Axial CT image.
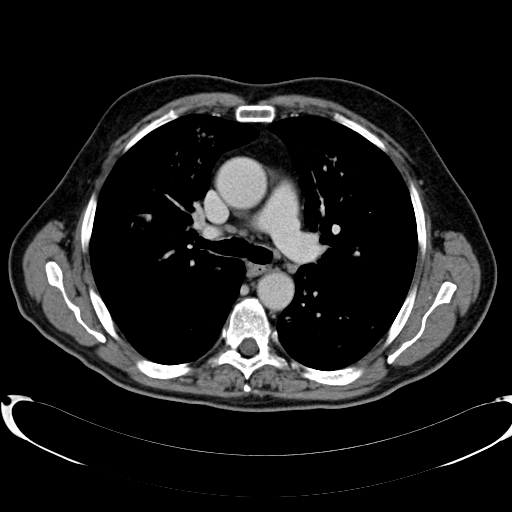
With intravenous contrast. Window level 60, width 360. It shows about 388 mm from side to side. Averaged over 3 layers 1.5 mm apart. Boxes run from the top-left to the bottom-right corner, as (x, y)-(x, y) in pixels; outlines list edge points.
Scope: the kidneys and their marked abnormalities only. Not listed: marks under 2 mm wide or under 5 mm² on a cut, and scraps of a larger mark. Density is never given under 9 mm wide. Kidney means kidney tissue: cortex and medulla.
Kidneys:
This slice is about 19 cm above the level of the kidneys and shows no kidney.